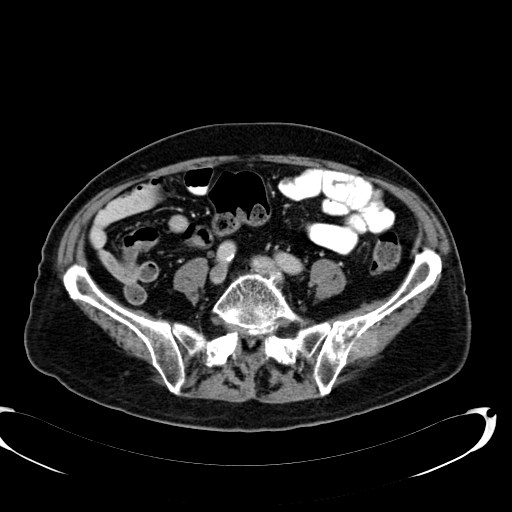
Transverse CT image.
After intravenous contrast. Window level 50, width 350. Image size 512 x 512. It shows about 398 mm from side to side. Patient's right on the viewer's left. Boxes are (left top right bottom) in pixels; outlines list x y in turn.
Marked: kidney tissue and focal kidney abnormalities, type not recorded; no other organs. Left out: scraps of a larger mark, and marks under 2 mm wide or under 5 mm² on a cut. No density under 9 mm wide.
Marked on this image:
No kidney is on this slice, which lies about 7 cm below the level of the kidneys.